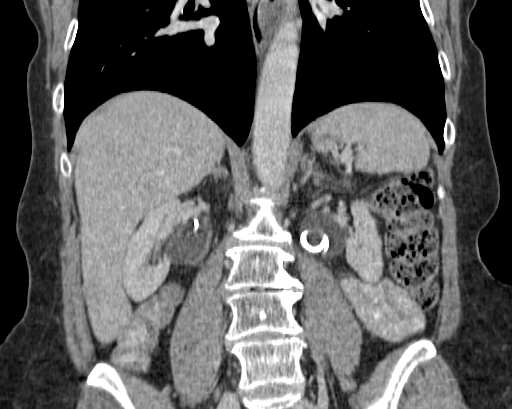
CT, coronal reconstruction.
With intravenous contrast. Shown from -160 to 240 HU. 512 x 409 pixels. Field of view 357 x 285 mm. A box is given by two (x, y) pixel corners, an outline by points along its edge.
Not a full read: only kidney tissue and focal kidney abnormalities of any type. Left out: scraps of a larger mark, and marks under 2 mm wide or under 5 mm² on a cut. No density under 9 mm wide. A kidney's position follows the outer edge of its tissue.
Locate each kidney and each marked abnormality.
Right kidney tissue: (123, 198)-(183, 303). The left renal parenchyma is at (344, 199)-(385, 284).
No focal abnormality is recorded in either kidney on this cut.